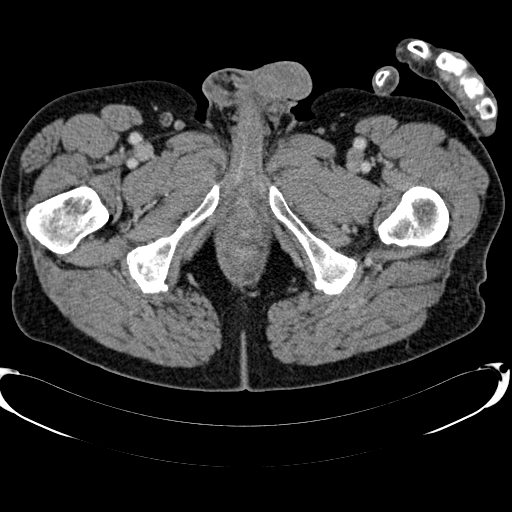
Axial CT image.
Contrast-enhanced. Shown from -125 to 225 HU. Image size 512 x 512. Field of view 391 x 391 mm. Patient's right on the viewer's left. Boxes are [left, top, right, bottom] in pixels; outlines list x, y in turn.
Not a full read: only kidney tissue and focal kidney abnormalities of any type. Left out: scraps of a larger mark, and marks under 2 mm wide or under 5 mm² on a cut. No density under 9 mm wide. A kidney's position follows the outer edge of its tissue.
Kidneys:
The slice lies below the level of the kidneys, by about 22 cm; no kidney tissue is cut.